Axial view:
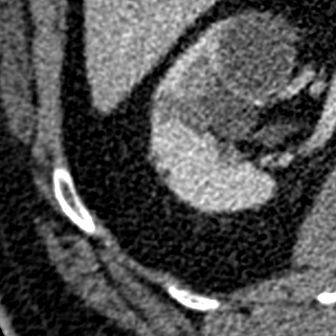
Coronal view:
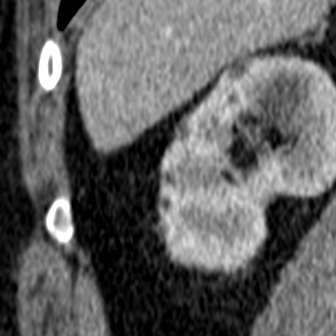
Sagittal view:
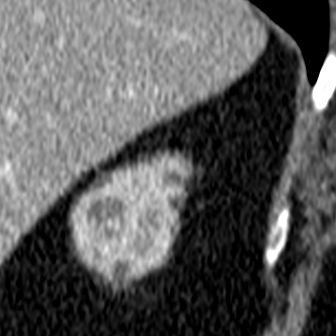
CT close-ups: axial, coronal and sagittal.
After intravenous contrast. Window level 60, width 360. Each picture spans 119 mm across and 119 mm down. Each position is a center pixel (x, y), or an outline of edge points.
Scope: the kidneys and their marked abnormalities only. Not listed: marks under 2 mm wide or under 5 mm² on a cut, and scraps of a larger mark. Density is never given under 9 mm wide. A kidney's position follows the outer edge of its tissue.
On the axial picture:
Right kidney tissue: outline (221, 21) (229, 22) (221, 31) (221, 38) (219, 40) (223, 70) (244, 89) (263, 95) (274, 92) (276, 95) (271, 100) (254, 102) (250, 98) (224, 85) (215, 85) (212, 89) (212, 95) (210, 97) (210, 121) (208, 123) (213, 124) (215, 130) (211, 131) (202, 127) (199, 130) (199, 136) (212, 142) (216, 146) (222, 159) (228, 162) (251, 162) (253, 166) (269, 173) (277, 184) (276, 194) (267, 203) (259, 208) (253, 210) (242, 210) (236, 214) (228, 214) (221, 210) (212, 214) (206, 210) (202, 210) (186, 203) (170, 187) (169, 181) (172, 178) (172, 172) (168, 168) (155, 167) (155, 159) (153, 157) (153, 111) (155, 109) (155, 96) (161, 86) (162, 80) (181, 55) (189, 49) (211, 25); the slice crosses its middle third.
[{"finding": "focal abnormality", "kidney": "right", "site": "posterolateral part", "size": "6 by 5 mm", "location": "center (164, 175)"},
{"finding": "focal abnormality", "kidney": "right", "size": "21 by 17 mm", "density": "about 10 HU inside, darker than the nearby kidney tissue (about 60 HU)", "location": "center (234, 112)"},
{"finding": "focal abnormality", "kidney": "right", "site": "anteromedial part", "size": "30 by 28 mm", "density": "about 10 HU inside, close to water in density, hypodense to the adjacent parenchyma (85 HU)", "location": "center (257, 53)"}]
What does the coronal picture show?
Right kidney tissue: outline (262, 57) (290, 57) (299, 61) (306, 61) (311, 65) (319, 65) (335, 86) (335, 178) (319, 196) (293, 196) (289, 193) (281, 193) (275, 196) (263, 210) (261, 241) (251, 263) (234, 276) (214, 276) (200, 270) (184, 257) (178, 255) (167, 242) (164, 228) (164, 214) (169, 210) (172, 203) (170, 199) (163, 194) (163, 185) (177, 181) (173, 172) (162, 170) (162, 163) (164, 155) (170, 150) (176, 141) (184, 143) (191, 135) (191, 132) (188, 128) (190, 117) (221, 77) (226, 73) (234, 77) (245, 77) (251, 72) (256, 62).
[{"finding": "focal abnormality", "kidney": "right", "site": "lateral part", "size": "6 by 5 mm", "location": "center (165, 204)"},
{"finding": "focal abnormality", "kidney": "right", "site": "lateral middle third", "size": "6 by 5 mm", "location": "center (169, 177)"},
{"finding": "focal abnormality", "kidney": "right", "site": "lateral middle third", "size": "8 by 6 mm", "location": "center (183, 132)"},
{"finding": "focal abnormality", "kidney": "right", "size": "12 by 8 mm", "location": "center (241, 66)"},
{"finding": "focal abnormality", "kidney": "right", "site": "upper third", "size": "18 by 18 mm", "location": "center (281, 95)"}]
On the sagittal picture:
Right kidney tissue: outline (160, 155) (174, 155) (182, 166) (188, 168) (185, 182) (182, 183) (184, 184) (182, 190) (178, 195) (171, 196) (167, 199) (169, 208) (175, 215) (175, 223) (172, 242) (166, 258) (151, 272) (135, 277) (125, 285) (119, 285) (117, 283) (118, 278) (128, 270) (128, 266) (121, 261) (117, 260) (112, 267) (113, 284) (110, 285) (82, 258) (74, 246) (72, 242) (71, 210) (78, 200) (90, 190) (100, 188) (109, 183) (114, 174) (121, 167) (134, 163) (152, 162).
[{"finding": "focal abnormality", "kidney": "right", "notes": "smaller than 5 mm in this plane", "location": "center (95, 252)"},
{"finding": "focal abnormality", "kidney": "right", "site": "anterior part", "size": "8 by 6 mm", "location": "center (103, 179)"},
{"finding": "focal abnormality", "kidney": "right", "site": "lower third", "size": "8 by 6 mm", "location": "center (120, 271)"},
{"finding": "focal abnormality", "kidney": "right", "site": "posterior part", "size": "6 by 5 mm", "location": "center (172, 177)"},
{"finding": "focal abnormality", "kidney": "right", "site": "posterior part", "size": "6 by 6 mm", "location": "center (174, 204)"}]
Axial center (164, 175), coronal center (165, 204) and sagittal center (174, 204) show the same focal abnormality: right kidney, posterolateral part, at the junction of the lower third and middle third, 5 x 5 x 6 mm (transverse x AP x craniocaudal).